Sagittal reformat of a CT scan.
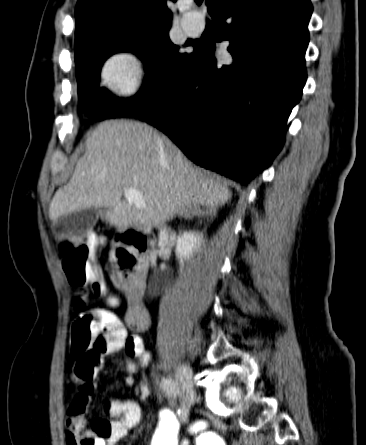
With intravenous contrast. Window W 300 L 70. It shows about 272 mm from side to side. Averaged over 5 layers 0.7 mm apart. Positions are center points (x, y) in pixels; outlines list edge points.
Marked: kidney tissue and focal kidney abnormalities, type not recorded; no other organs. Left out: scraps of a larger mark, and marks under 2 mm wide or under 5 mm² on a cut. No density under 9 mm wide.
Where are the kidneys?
Right kidney tissue: outline (185, 232) (199, 234) (201, 243) (195, 249) (192, 257) (186, 258) (183, 260) (177, 257) (176, 255) (176, 240) (181, 234).
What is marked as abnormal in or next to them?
The right kidney shows no marked focal abnormality here.